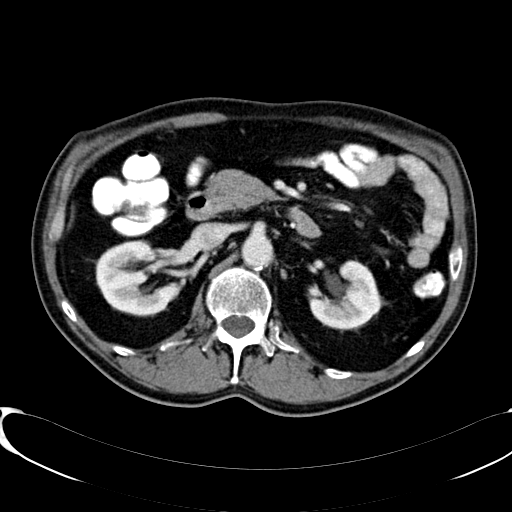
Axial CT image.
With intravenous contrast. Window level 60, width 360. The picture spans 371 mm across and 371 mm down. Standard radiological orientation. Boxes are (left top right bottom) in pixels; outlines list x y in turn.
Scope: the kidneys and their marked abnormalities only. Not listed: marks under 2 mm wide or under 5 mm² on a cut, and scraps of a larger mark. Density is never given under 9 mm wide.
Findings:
Right kidney tissue: (94 240 181 318), at the level of its middle third. Left kidney (307 259 383 332), cut through its middle third.
No abnormality is recorded in either kidney on this cut.